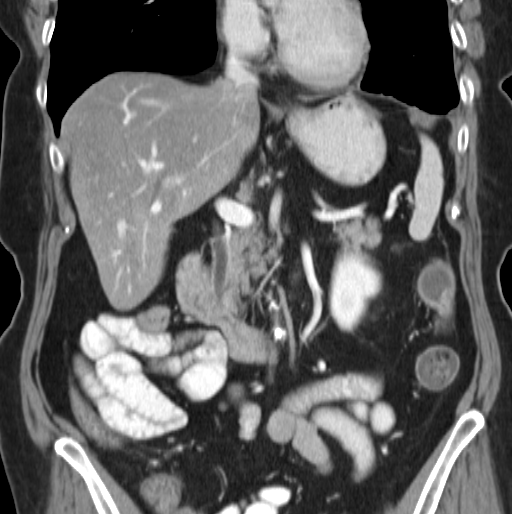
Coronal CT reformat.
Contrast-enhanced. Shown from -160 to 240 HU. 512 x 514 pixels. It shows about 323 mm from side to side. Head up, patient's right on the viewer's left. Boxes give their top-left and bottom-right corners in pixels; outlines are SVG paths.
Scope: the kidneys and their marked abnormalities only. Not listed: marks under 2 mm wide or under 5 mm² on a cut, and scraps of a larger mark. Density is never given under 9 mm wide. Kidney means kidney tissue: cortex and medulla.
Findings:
The right kidney is not seen on this cut. Left kidney x1=329 y1=250 x2=380 y2=329.
No focal abnormality is marked in the left kidney on this image.